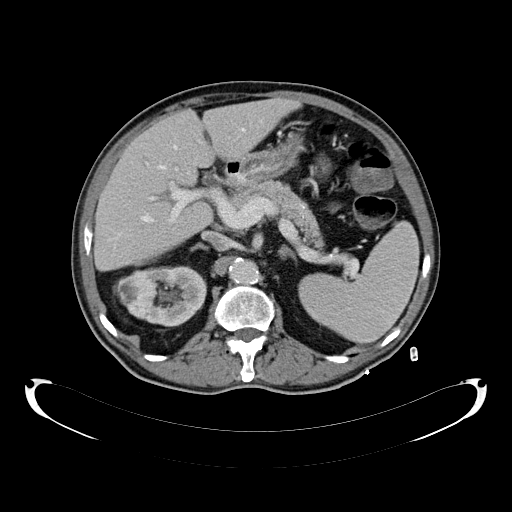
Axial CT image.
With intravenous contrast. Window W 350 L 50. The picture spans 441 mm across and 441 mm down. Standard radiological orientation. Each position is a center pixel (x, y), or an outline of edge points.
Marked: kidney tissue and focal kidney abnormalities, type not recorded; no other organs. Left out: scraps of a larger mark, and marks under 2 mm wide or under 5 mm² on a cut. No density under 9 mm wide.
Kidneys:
Right kidney tissue: outline (165, 267) (187, 267) (201, 275) (207, 285) (206, 297) (200, 310) (178, 326) (163, 326) (158, 323) (148, 323) (147, 321) (144, 321) (143, 318) (135, 317) (120, 302) (116, 292) (116, 286) (120, 279) (133, 272) (160, 269). The left kidney ends at about this level.
The right kidney has an abnormality of 2.0 x 1.6 cm, lateral part, at center (129, 291); about 45 HU inside, lower than the kidney tissue beside it (about 120 HU). Abnormality of the right kidney, at center (125, 320); seen only at its margin on this cut.